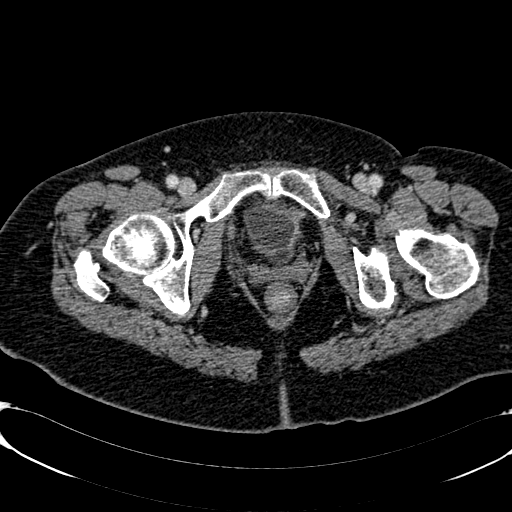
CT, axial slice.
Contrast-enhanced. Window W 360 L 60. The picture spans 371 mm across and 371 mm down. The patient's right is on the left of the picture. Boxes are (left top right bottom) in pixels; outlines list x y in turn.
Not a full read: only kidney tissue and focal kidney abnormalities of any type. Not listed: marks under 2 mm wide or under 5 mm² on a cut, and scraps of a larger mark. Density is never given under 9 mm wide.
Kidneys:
The slice lies below the level of the kidneys, by roughly 18 cm; no kidney tissue is cut.